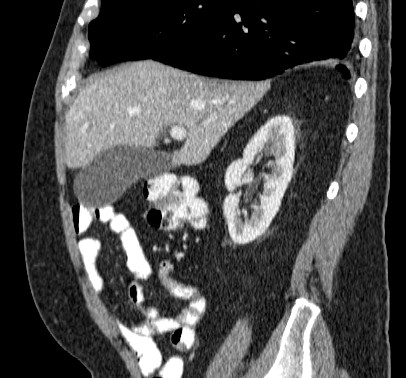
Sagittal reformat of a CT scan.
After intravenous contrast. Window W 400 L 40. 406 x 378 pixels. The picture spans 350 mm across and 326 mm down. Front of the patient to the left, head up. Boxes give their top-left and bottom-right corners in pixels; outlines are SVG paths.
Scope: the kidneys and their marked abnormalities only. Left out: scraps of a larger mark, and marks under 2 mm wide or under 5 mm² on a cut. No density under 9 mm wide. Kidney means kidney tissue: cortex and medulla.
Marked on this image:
Right kidney tissue: outline M275 115H287L294 125V174L287 190L284 193L279 211L275 215L272 223L268 227L267 232L250 244H246L244 246H236L231 240L229 227L224 216V200L230 192L225 185V174L230 164L234 160H237L243 156L245 148L254 134L270 118H273Z.
No focal abnormality is marked in the right kidney on this image.